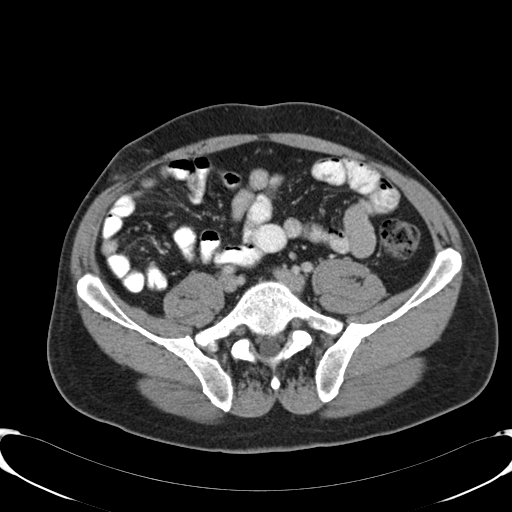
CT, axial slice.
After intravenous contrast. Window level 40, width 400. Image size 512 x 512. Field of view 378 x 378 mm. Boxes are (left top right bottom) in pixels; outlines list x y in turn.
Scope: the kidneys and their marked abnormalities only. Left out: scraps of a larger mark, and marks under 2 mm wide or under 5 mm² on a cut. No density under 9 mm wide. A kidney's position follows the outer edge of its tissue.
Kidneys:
The slice lies below the level of the kidney, by roughly 4 cm; no kidney tissue is cut.